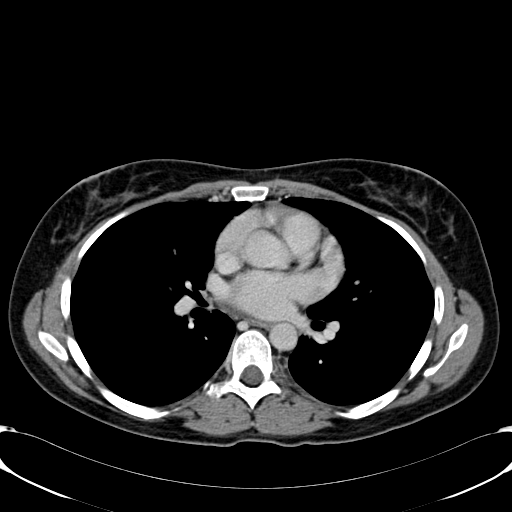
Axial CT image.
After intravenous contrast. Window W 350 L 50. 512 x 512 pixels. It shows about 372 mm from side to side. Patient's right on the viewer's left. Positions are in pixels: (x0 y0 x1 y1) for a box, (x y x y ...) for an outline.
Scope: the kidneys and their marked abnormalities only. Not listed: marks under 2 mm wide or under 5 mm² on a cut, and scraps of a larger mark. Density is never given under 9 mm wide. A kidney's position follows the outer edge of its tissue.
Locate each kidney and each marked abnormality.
No kidney is on this slice, which lies roughly 10 cm above the level of the kidneys.